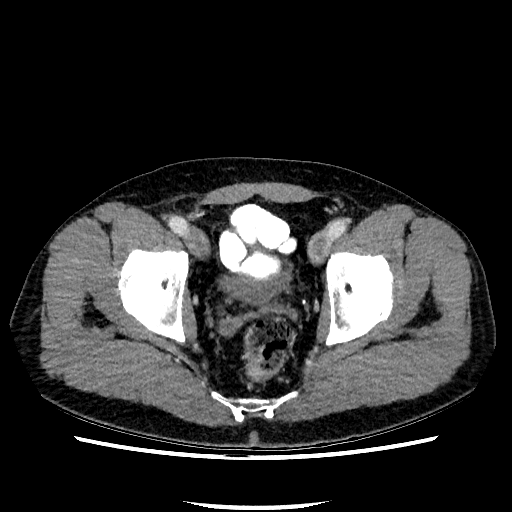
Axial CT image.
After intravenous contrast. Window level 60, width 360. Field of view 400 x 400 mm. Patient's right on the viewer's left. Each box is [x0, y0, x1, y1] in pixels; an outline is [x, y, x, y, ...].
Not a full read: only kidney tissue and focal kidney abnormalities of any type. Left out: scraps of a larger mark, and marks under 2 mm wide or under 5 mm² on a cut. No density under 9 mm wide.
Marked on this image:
The slice lies below the level of the kidneys, by roughly 17 cm; no kidney tissue is cut.